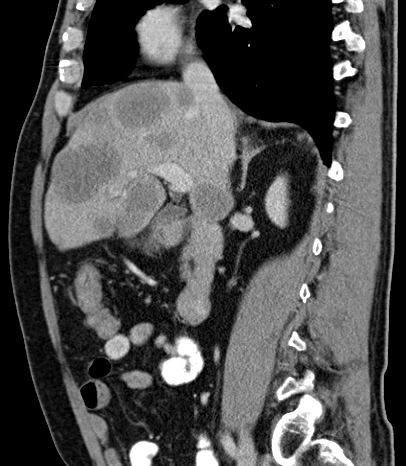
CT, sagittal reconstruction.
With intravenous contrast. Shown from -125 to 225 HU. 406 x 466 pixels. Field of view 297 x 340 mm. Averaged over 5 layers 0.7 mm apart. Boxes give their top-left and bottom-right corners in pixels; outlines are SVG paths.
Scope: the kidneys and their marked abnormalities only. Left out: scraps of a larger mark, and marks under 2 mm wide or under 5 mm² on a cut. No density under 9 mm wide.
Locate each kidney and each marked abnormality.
Right kidney tissue: x1=264 y1=174 x2=291 y2=229.
No focal abnormality is recorded in the right kidney on this cut.